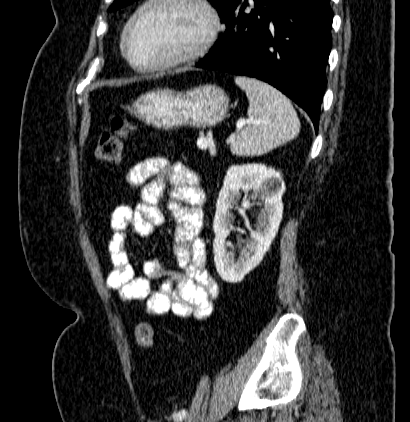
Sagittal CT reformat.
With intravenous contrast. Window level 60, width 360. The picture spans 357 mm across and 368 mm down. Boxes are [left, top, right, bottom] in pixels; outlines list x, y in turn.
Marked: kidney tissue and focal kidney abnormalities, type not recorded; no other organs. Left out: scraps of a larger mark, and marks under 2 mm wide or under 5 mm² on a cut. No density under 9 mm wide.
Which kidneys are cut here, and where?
Left kidney tissue: outline [255, 164, 264, 165, 268, 169, 274, 169, 280, 173, 281, 179, 275, 176, 273, 176, 268, 181, 265, 181, 263, 185, 269, 190, 270, 194, 275, 194, 282, 188, 282, 182, 285, 183, 285, 193, 283, 194, 282, 198, 283, 215, 281, 218, 277, 234, 262, 260, 240, 282, 233, 284, 230, 282, 225, 282, 223, 279, 221, 279, 217, 272, 213, 252, 213, 243, 216, 236, 215, 232, 213, 230, 213, 220, 216, 212, 216, 205, 220, 189, 224, 185, 225, 177, 228, 170, 234, 165].
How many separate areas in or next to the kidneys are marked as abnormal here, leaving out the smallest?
One.
- Lesion of the left kidney, posterior part, 1.7 x 1.7 cm, at [262, 175, 283, 196]; about 25 HU inside, darker than the nearby kidney tissue (about 155 HU).